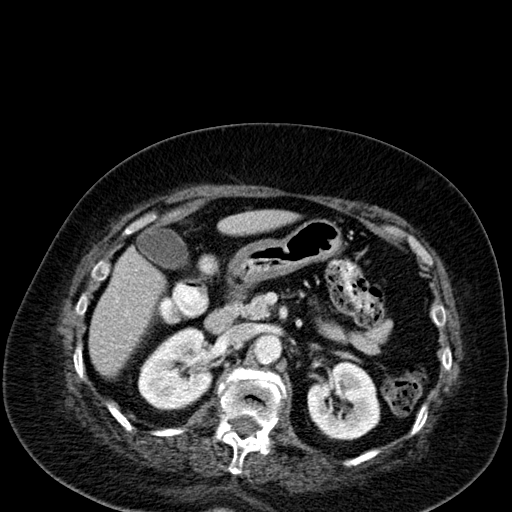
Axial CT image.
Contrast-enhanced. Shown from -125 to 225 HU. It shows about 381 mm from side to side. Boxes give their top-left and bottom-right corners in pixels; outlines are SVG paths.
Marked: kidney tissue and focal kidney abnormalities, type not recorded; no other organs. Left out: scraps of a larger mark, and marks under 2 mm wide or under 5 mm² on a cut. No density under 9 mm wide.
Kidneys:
The right renal parenchyma is at x1=137 y1=327 x2=214 y2=412. The left renal parenchyma is at x1=306 y1=361 x2=381 y2=441.
No focal abnormality is marked in either kidney on this image.